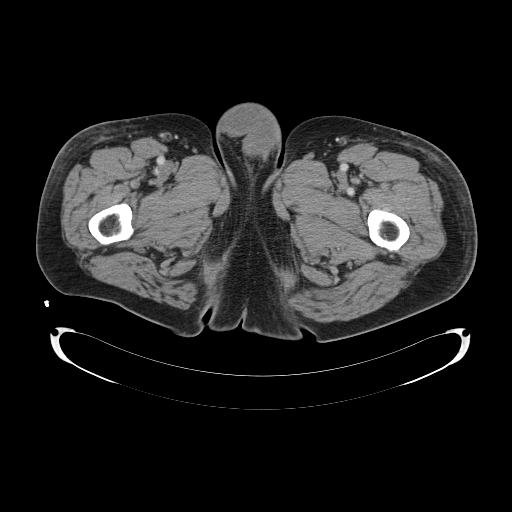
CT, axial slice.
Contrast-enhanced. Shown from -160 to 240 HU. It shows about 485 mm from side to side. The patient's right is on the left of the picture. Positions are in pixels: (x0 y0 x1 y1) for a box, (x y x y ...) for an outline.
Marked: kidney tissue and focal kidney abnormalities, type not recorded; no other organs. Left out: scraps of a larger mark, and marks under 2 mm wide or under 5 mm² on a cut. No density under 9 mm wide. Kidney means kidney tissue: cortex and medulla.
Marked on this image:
The slice lies below the level of the kidneys, by roughly 24 cm; no kidney tissue is cut.